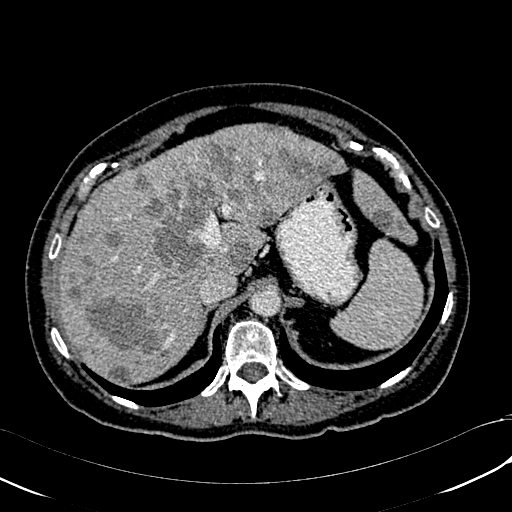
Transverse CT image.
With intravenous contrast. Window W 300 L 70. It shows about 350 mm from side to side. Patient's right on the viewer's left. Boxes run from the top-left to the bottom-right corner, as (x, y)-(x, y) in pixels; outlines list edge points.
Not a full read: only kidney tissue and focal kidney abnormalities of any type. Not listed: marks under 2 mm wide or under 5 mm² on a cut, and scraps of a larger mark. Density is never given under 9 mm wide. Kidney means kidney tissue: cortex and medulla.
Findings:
No kidney is on this slice, which lies less than 3 cm above the level of the kidneys.